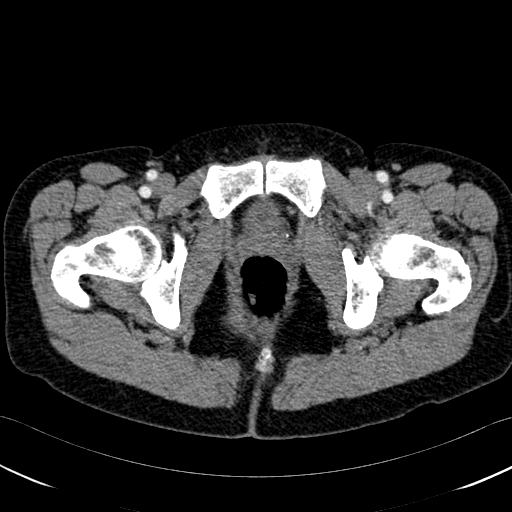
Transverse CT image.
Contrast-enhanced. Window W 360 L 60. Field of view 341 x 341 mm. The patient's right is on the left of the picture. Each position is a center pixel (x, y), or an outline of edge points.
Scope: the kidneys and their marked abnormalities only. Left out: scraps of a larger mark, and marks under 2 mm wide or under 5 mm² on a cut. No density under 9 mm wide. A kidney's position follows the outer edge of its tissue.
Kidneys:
No kidney is on this slice, which lies roughly 20 cm below the level of the kidneys.